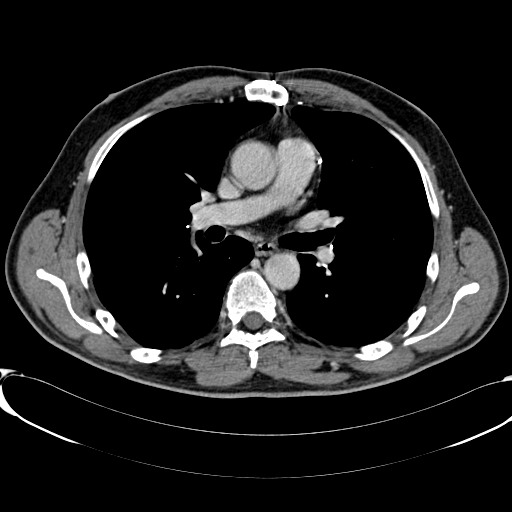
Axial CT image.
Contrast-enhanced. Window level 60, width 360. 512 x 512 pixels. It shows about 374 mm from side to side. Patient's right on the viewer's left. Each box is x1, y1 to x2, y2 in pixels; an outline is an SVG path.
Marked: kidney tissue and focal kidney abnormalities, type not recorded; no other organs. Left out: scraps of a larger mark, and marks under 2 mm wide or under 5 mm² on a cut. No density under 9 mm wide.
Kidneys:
No kidney is on this slice, which lies roughly 13 cm above the level of the kidneys.